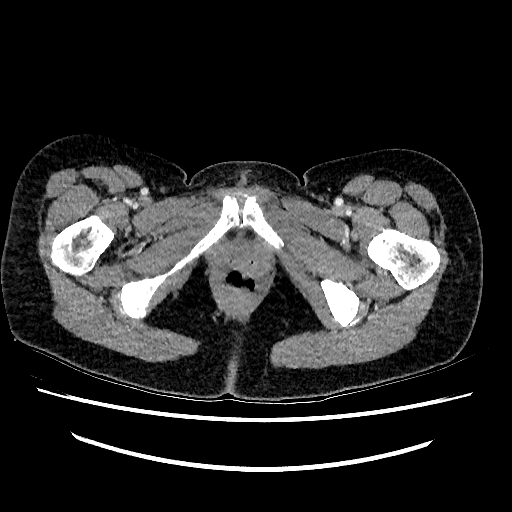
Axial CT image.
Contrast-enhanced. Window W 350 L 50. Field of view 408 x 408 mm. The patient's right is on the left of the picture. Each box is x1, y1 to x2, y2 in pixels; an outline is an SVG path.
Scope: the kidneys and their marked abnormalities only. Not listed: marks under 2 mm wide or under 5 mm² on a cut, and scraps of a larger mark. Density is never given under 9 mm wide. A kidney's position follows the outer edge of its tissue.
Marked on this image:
The slice lies below the level of the kidneys, by roughly 23 cm; no kidney tissue is cut.